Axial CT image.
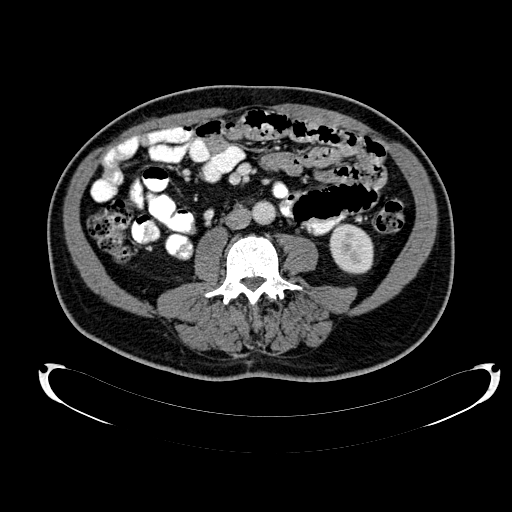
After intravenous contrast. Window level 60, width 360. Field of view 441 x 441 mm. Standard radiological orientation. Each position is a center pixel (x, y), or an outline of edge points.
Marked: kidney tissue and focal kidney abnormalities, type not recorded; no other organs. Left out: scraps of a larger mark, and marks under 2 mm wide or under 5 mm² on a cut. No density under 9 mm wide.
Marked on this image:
No right kidney on this image. Left kidney tissue: outline (342, 224) (351, 224) (356, 226) (357, 228) (365, 231) (372, 240) (374, 247) (373, 265) (365, 273) (348, 273) (340, 268) (333, 259) (330, 248) (332, 232); the slice crosses its lower pole.
No lesion is recorded in the left kidney on this cut.